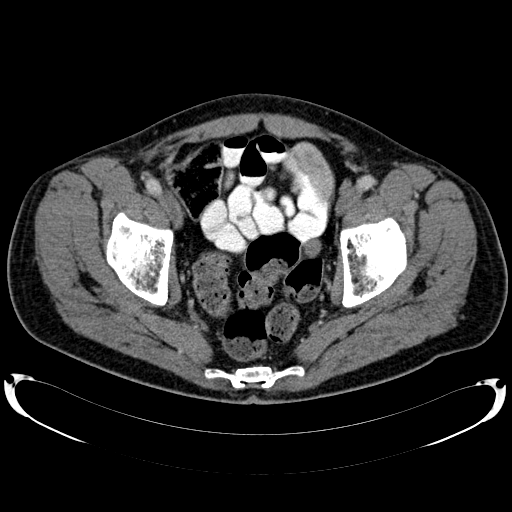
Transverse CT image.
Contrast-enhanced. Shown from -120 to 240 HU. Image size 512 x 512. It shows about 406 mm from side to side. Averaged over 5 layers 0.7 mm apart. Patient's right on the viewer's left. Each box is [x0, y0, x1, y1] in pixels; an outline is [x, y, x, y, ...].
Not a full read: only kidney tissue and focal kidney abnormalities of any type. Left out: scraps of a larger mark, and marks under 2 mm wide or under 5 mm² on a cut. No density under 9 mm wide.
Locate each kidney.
No kidney is on this slice, which lies roughly 15 cm below the level of the kidneys.
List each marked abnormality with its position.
None.